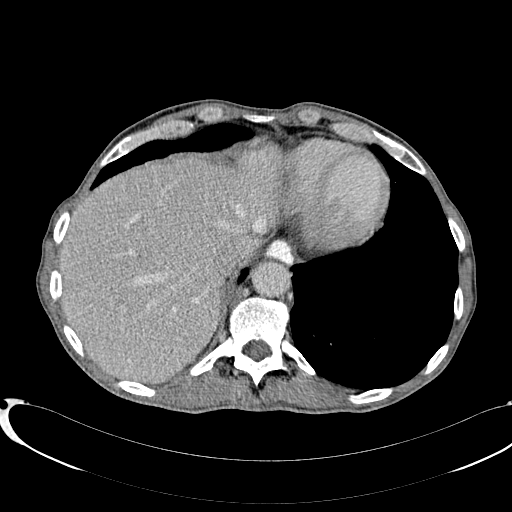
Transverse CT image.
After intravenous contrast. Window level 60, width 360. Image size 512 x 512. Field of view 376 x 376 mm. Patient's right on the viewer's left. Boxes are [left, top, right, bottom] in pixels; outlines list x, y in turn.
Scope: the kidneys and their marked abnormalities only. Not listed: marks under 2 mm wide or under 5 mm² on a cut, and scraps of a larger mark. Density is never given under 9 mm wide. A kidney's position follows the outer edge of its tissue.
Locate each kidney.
This slice is less than 3 cm above the level of the kidneys and shows no kidney.
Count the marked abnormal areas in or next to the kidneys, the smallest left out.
None.